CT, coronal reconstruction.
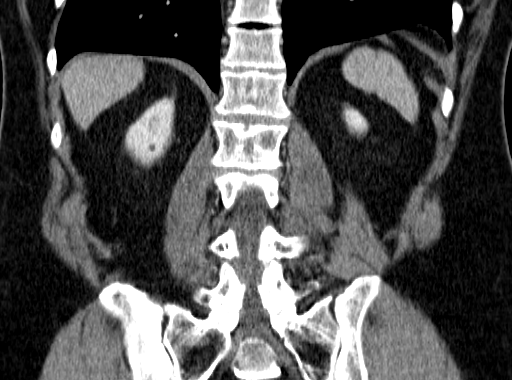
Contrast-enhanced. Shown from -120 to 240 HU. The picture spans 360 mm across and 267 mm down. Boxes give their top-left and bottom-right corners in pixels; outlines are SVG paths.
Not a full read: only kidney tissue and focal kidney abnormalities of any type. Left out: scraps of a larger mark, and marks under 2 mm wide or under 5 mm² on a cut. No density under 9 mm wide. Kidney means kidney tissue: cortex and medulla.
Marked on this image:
The right renal parenchyma is at x1=125 y1=96 x2=176 y2=166. The left renal parenchyma is at x1=342 y1=105 x2=369 y2=136.
5 x 5 mm focal abnormality of the right kidney, at x1=148 y1=143 x2=157 y2=152.
The left kidney shows no marked focal abnormality here.